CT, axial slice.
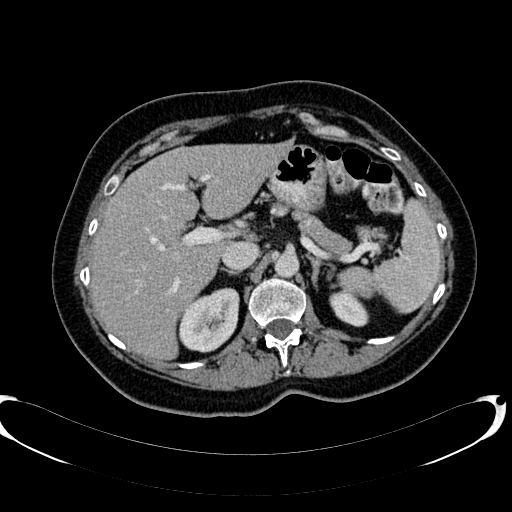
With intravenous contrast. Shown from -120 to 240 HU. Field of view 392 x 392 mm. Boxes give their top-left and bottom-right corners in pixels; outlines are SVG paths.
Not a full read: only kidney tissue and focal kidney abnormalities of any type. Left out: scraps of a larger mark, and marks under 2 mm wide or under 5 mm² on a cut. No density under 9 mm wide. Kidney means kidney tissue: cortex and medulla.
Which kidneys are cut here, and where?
Right kidney x1=178 y1=287 x2=241 y2=354, at the level of its upper third. Left kidney tissue: x1=328 y1=291 x2=369 y2=329; the slice crosses its upper third.
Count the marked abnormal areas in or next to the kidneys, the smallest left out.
None.
No focal abnormality is marked in either kidney on this image.